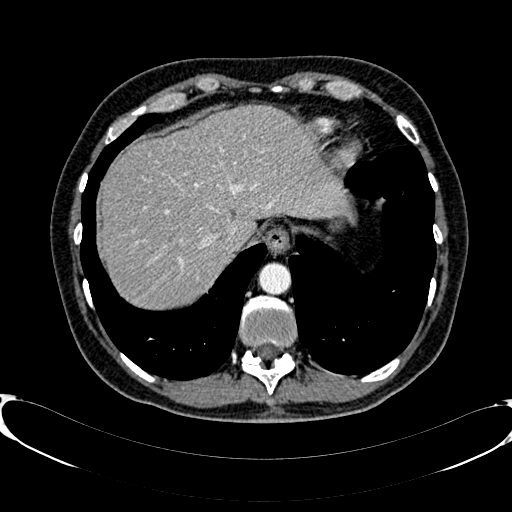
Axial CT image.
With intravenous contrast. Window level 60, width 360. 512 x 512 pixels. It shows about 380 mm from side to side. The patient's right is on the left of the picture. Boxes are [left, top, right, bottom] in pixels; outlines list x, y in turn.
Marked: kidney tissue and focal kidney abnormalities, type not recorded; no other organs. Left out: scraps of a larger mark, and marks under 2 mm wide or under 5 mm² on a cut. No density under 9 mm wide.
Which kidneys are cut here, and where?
The slice lies above the level of the kidneys, by roughly 6 cm; no kidney tissue is cut.
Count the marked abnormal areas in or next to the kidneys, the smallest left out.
None.